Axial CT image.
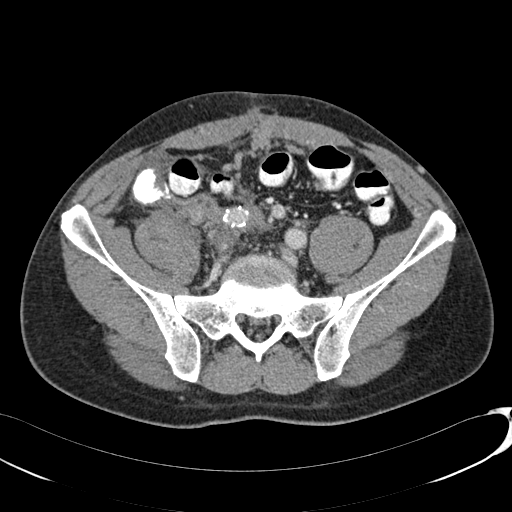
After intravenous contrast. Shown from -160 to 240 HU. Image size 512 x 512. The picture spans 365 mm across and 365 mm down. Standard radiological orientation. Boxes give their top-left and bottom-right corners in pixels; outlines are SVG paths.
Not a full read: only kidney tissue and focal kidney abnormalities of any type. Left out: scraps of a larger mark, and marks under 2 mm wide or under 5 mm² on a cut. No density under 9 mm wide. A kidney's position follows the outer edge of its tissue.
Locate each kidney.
No kidney is on this slice, which lies about 8 cm below the level of the kidneys.
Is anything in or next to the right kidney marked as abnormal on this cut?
No.
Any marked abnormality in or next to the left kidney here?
No.